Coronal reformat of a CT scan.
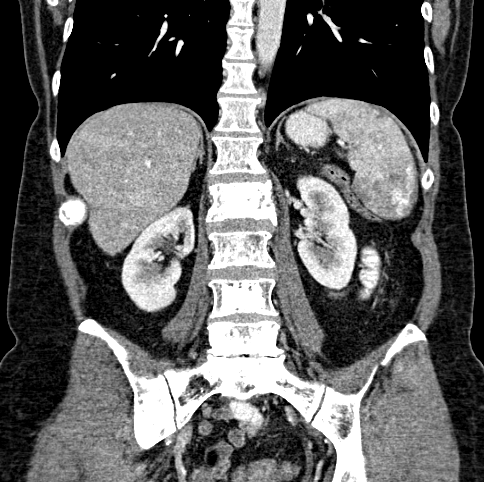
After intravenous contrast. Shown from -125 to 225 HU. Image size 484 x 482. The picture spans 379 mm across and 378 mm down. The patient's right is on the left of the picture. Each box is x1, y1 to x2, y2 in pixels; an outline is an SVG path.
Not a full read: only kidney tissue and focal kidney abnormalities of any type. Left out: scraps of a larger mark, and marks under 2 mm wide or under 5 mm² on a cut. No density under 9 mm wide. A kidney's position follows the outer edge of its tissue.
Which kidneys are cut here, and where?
Right kidney tissue: x1=120 y1=207 x2=197 y2=310. The left renal parenchyma is at x1=296 y1=177 x2=358 y2=290.
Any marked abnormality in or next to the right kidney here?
No. No abnormality is recorded in the right kidney on this cut.
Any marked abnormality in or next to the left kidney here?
No. No abnormality is recorded in the left kidney on this cut.